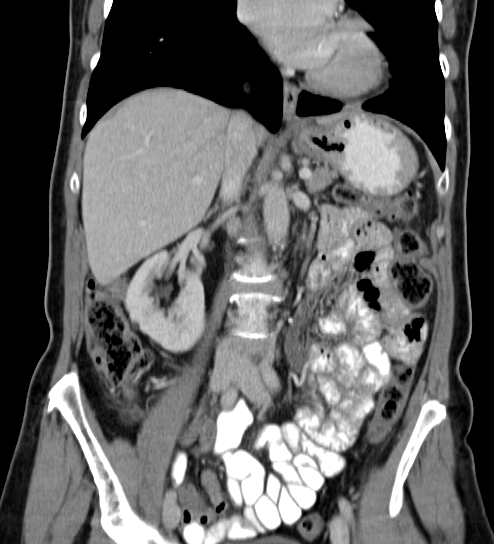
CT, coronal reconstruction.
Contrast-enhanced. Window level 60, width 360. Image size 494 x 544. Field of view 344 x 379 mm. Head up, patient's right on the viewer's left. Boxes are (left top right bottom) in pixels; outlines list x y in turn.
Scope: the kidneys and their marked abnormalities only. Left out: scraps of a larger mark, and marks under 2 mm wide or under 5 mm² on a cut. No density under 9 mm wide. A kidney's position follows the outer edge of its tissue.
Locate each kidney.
Right kidney tissue: outline (161 250 166 250 168 252 168 263 162 275 154 281 152 289 152 295 154 301 159 309 167 313 175 305 178 296 181 292 184 277 187 272 195 272 199 276 204 290 204 328 195 344 185 352 174 352 163 347 161 344 158 344 150 336 141 330 136 321 131 320 130 314 126 306 126 294 136 272 146 259). No left kidney on this image.
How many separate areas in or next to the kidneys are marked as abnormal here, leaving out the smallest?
One.
7 mm focal lesion of the right kidney, lateral part, at (131 319 141 331).